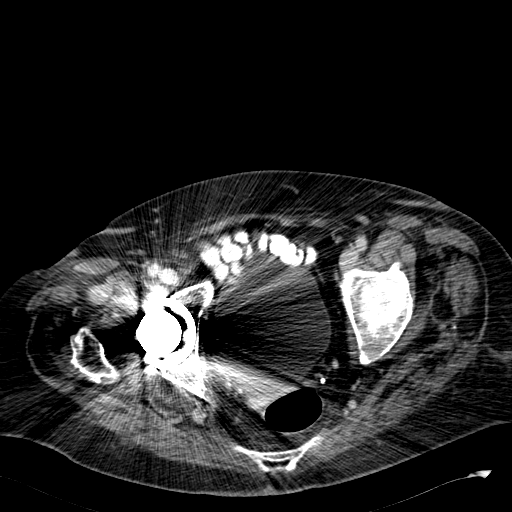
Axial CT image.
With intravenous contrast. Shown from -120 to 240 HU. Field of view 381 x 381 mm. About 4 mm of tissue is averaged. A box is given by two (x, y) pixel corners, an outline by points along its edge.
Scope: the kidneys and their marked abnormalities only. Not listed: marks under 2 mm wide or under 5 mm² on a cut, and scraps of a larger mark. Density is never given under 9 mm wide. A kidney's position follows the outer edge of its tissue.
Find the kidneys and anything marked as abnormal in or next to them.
The slice lies below the level of the kidneys, by about 13 cm; no kidney tissue is cut.